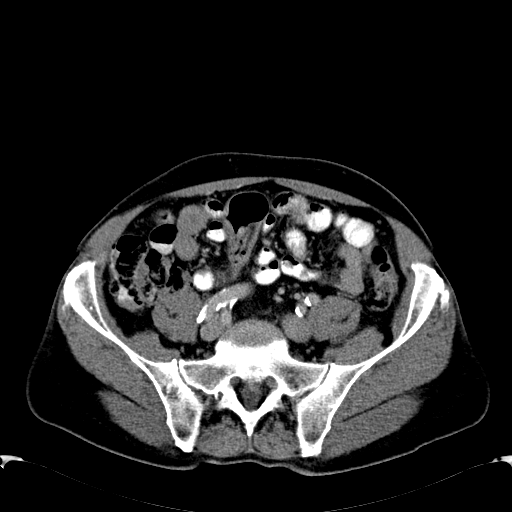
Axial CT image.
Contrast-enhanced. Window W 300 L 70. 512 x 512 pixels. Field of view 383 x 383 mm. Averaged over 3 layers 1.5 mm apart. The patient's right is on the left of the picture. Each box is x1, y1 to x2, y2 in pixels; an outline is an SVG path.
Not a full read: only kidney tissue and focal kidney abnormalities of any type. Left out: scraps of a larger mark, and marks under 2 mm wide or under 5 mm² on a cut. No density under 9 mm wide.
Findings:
The slice lies below the level of the kidneys, by roughly 7 cm; no kidney tissue is cut.